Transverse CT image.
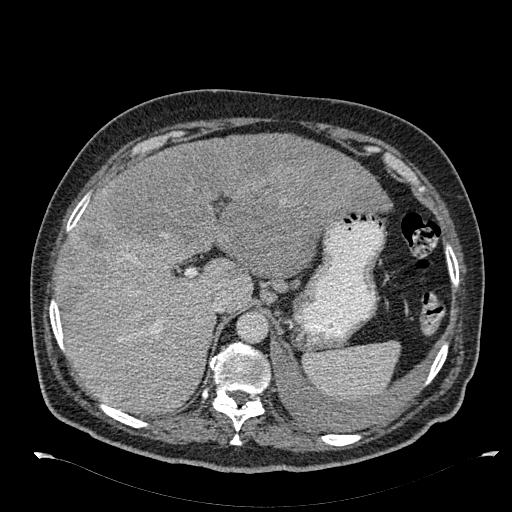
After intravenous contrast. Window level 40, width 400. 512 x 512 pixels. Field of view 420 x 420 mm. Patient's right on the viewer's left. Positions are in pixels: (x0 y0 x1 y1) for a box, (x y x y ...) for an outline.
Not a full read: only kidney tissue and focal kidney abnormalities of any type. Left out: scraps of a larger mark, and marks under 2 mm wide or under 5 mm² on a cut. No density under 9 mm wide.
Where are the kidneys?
No kidney is on this slice, which lies about 3 cm above the level of the kidneys.
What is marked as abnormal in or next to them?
None.